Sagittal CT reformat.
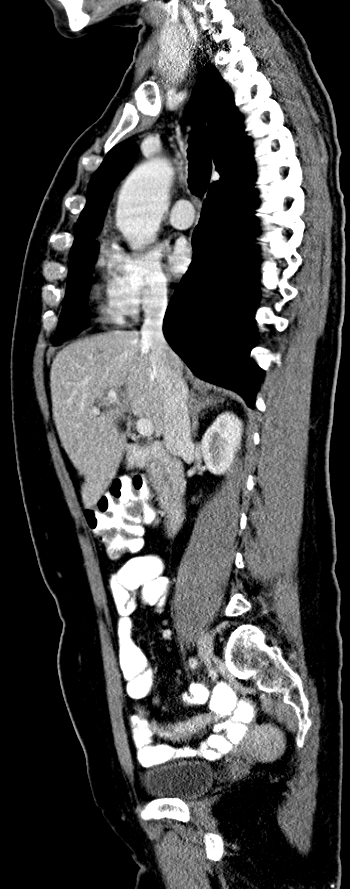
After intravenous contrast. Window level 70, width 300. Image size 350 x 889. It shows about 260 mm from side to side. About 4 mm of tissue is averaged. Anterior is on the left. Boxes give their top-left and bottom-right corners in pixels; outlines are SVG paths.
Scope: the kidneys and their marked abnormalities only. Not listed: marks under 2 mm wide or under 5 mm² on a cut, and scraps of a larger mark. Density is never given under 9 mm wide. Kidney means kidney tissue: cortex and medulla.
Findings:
Right kidney tissue: outline M227 413H231L238 420L241 426L242 435L237 443V447L234 452L233 462L229 469L224 473H215L208 469L204 461L202 439L214 421L223 414Z.
The right kidney shows no marked lesion here.